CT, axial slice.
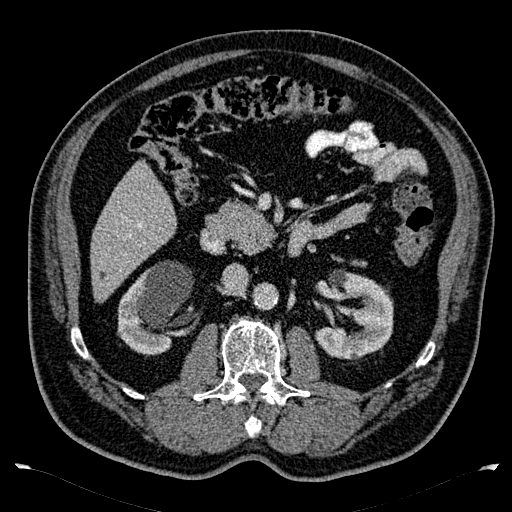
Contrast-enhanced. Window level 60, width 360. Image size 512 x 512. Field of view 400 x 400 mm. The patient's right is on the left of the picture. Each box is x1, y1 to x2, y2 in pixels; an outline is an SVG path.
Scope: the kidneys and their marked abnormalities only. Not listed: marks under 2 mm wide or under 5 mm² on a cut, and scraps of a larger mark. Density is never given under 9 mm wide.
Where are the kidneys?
Right kidney tissue: outline M148 269L149 270L146 276L147 282L136 302L137 313L142 319L139 324V326L153 333L166 332L170 339L171 346L167 351L161 354H142L131 347L121 338L123 335L121 332H117L120 301L123 299L125 294L141 274Z, cut through its mid portion. Left kidney tissue: outline M348 274L361 275L365 276L366 278L374 280L388 293L393 303V332L388 342L379 351L368 353L367 355L361 358H358V355L355 352L351 353L349 355V358H340L329 355L320 346L316 339V333L323 328H340L343 329L348 335H354L361 332L362 327L357 324L355 316H359L366 305L364 299L361 297H347L343 286L349 279Z, cut through its mid portion.
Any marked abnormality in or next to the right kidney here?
Yes. Right renal focal lesion, at x1=116 y1=330 x2=124 y2=338; smaller than 5 mm in this plane. Focal lesion of the right kidney, anteromedial part, 55 mm, outline M165 261H174L187 266L192 273L194 283L188 299L167 323L163 327H152L147 325L138 316L136 301L147 281L146 275L150 268L156 264Z; average density 10 HU, near water density, darker than the nearby kidney tissue (about 85 HU).
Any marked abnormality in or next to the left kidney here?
Yes. The left kidney has a focal lesion of 16 mm, anteromedial part, at x1=327 y1=268 x2=350 y2=287; about 5 HU inside, close to water in density, hypodense to the adjacent parenchyma (125 HU). Focal lesion of the left kidney, posterior part, 7 mm, at x1=348 y1=351 x2=359 y2=361.